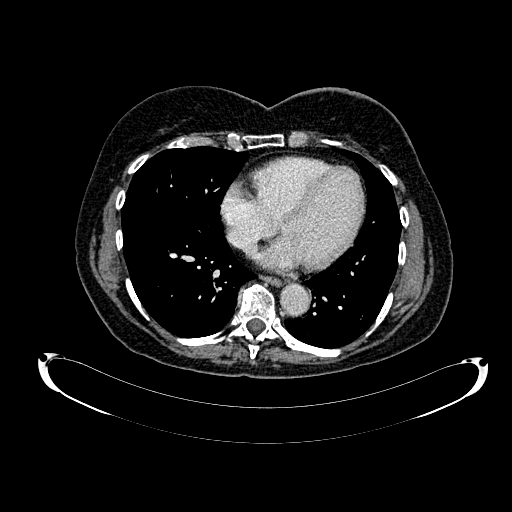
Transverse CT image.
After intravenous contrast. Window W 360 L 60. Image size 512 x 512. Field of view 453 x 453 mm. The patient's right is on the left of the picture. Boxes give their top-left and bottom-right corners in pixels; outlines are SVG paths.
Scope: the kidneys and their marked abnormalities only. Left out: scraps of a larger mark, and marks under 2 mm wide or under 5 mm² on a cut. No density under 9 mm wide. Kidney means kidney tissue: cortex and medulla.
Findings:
No kidney is on this slice, which lies about 9 cm above the level of the kidneys.